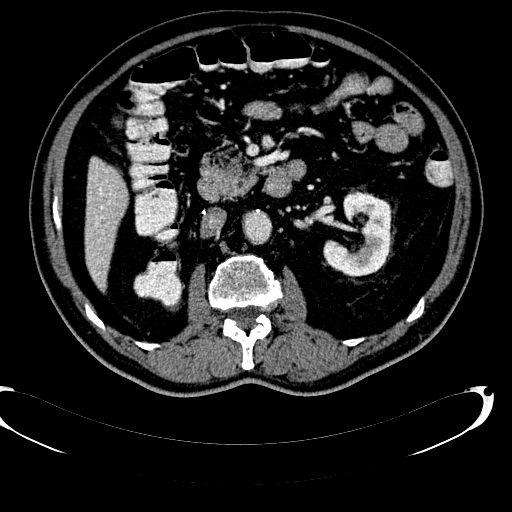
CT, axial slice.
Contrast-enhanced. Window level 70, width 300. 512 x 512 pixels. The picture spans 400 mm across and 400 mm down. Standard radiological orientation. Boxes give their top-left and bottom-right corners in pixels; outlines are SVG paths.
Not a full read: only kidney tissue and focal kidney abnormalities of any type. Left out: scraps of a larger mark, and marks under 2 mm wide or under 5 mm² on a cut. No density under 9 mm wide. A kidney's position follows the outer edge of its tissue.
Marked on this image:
The right kidney is absent. Left kidney tissue: outline M356 190L369 193L370 195L378 197L381 200L388 202L390 210L392 211V221L390 222L389 255L387 260L385 261V264L375 273L360 276H351L344 274L342 271L333 268L325 259L324 248L325 243L328 241L337 242L341 246L346 247L350 252L353 253L359 251L364 246L365 238L362 234V229L364 228L366 221L369 218L364 214H359L349 218L346 215V212L344 211V197L350 192L352 194H354Z, at the level of its middle third.
Abnormality of the left kidney, at x1=350 y1=188 x2=357 y2=195; seen only at its margin on this cut.